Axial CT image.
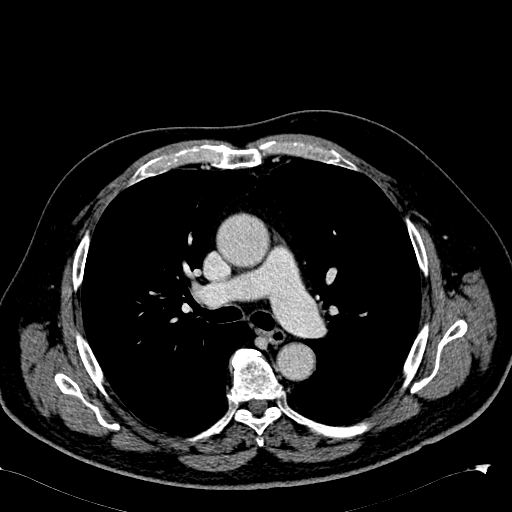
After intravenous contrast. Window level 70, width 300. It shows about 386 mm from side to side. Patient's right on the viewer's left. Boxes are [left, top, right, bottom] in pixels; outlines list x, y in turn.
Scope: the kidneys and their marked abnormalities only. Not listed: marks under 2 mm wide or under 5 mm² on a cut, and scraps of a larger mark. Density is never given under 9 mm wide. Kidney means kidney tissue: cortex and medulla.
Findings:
No kidney is on this slice, which lies about 20 cm above the level of the kidney.